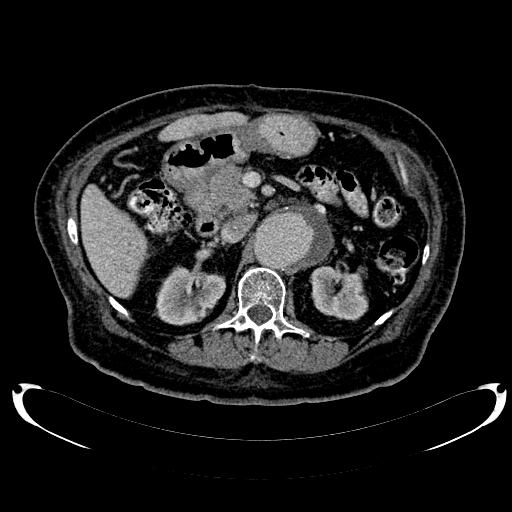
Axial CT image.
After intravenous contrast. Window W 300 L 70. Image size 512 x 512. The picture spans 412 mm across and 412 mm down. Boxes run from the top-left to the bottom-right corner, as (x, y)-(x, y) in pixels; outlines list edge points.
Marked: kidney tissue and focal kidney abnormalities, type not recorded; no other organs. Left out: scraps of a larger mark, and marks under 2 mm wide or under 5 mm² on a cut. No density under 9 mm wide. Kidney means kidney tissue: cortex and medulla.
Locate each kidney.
Right kidney tissue: outline (175, 267) (184, 267) (190, 273) (208, 273) (209, 275) (216, 275) (222, 277) (222, 279) (226, 282) (225, 291) (222, 294) (219, 301) (215, 304) (215, 306) (213, 308) (207, 307) (204, 310) (204, 318) (201, 316) (199, 316) (196, 318) (197, 322) (187, 323) (182, 326) (175, 326) (163, 321) (159, 316) (157, 307) (160, 288) (162, 287) (164, 281) (167, 279) (167, 277); the slice crosses its upper pole. Left kidney tissue: outline (323, 266) (332, 267) (336, 271) (336, 270) (343, 273) (350, 273) (351, 275) (352, 273) (360, 272) (360, 276) (362, 277) (364, 294) (368, 301) (367, 312) (362, 317) (355, 319) (352, 321) (351, 319) (343, 319) (335, 316) (329, 316) (328, 314) (322, 313) (314, 306) (312, 298) (312, 273) (316, 268), at the level of its upper pole.
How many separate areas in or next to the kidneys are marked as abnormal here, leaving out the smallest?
Five.
Focal lesion of the right kidney, posteromedial part, 0.6 x 0.6 cm, at (194, 303)-(203, 312).
0.5 x 0.3 cm focal lesion of the right kidney, posterior part, at (195, 315)-(203, 321).
Focal lesion of the right kidney, posteromedial part, 0.8 x 0.7 cm, at (203, 306)-(214, 317).
0.6 x 0.4 cm focal lesion of the left kidney, medial part, at (308, 275)-(314, 284).
0.6 x 0.4 cm focal lesion of the left kidney, anterolateral part, at (357, 266)-(365, 274).